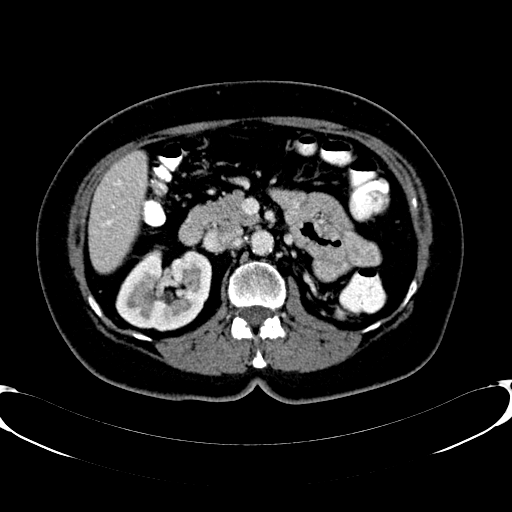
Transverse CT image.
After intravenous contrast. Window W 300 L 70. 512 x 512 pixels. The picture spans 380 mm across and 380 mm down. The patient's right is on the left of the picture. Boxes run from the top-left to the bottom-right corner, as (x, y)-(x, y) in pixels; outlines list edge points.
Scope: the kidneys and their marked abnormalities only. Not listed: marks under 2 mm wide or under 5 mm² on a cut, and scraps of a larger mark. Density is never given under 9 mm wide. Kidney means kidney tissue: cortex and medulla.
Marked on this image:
The right renal parenchyma is at (114, 247)-(214, 334). There is no left kidney.
No focal abnormality is recorded in the right kidney on this cut.